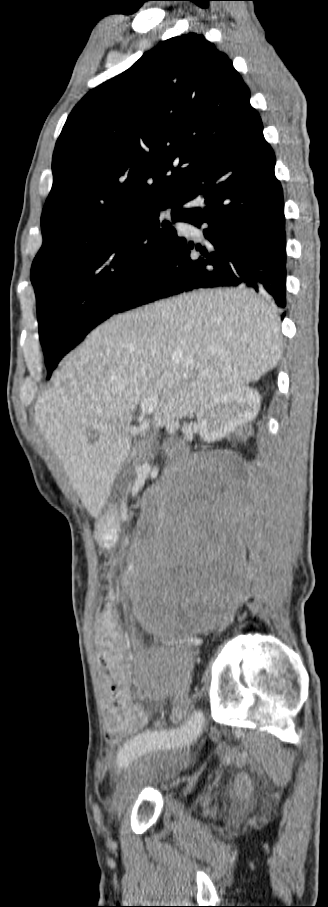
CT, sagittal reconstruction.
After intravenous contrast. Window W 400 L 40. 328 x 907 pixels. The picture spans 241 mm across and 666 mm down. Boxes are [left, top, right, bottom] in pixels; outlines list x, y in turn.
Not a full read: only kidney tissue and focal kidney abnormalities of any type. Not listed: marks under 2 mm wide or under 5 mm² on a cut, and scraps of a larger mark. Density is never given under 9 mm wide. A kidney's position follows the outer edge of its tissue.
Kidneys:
Right kidney tissue: outline [239, 386, 250, 386, 253, 390, 259, 393, 260, 406, 256, 417, 248, 427, 243, 427, 236, 435, 232, 435, 216, 443, 206, 443, 203, 441, 200, 435, 199, 426, 197, 424, 197, 411, 199, 407, 227, 390, 237, 388].
No focal abnormality is marked in the right kidney on this image.